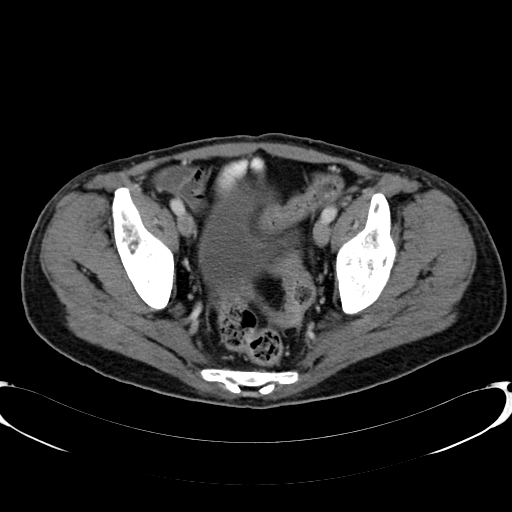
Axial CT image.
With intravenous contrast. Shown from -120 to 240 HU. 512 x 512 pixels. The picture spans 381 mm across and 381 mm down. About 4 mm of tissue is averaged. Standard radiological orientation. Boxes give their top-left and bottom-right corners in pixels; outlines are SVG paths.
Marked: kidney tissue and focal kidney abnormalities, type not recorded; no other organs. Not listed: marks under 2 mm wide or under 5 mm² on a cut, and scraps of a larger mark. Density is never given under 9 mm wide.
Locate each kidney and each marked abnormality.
The slice lies below the level of the kidneys, by about 15 cm; no kidney tissue is cut.